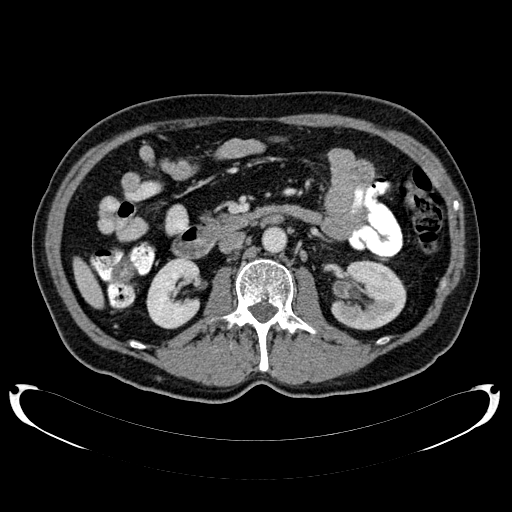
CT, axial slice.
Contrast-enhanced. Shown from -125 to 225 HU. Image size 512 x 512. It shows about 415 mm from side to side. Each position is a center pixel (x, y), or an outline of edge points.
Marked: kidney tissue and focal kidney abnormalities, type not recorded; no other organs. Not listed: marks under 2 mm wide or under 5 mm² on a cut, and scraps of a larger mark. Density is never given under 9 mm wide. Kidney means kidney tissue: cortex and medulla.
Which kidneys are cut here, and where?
Right kidney tissue: outline (175, 259) (188, 260) (193, 263) (196, 267) (198, 266) (199, 272) (195, 279) (179, 280) (180, 280) (173, 288) (175, 298) (177, 300) (200, 299) (200, 306) (199, 310) (189, 321) (175, 329) (167, 329) (162, 327) (151, 317) (147, 306) (147, 299) (148, 291) (150, 291) (156, 276) (166, 265) (171, 262) (170, 261). Left kidney tissue: outline (363, 260) (381, 263) (387, 266) (401, 280) (406, 290) (406, 303) (402, 311) (398, 314) (398, 316) (391, 322) (385, 324) (384, 326) (371, 330) (359, 330) (357, 328) (349, 327) (346, 324) (338, 321) (331, 312) (332, 303) (336, 301) (343, 301) (349, 303) (350, 305) (358, 306) (361, 308) (365, 308) (374, 301) (368, 295) (365, 285) (360, 283) (359, 281) (354, 281) (350, 279) (348, 275) (347, 269) (350, 263) (362, 262), at the level of its interpolar region.
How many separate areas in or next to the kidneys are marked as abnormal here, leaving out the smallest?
One.
- Lesion in the left renal pelvis, 1.3 x 1.1 cm, at center (341, 289); attenuation near 40 HU.
The right kidney shows no marked focal lesion here.